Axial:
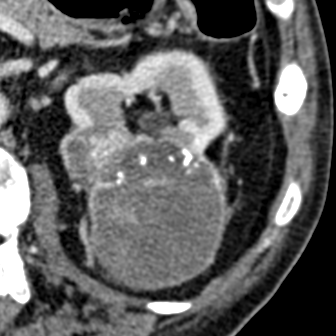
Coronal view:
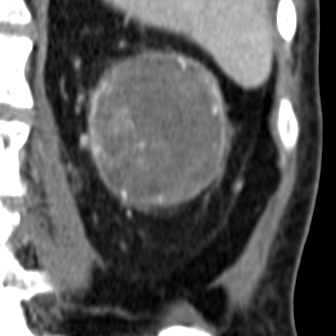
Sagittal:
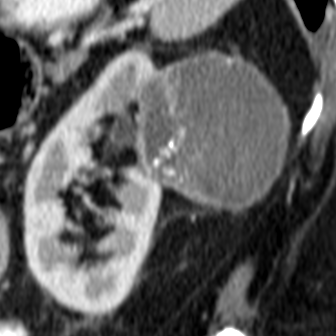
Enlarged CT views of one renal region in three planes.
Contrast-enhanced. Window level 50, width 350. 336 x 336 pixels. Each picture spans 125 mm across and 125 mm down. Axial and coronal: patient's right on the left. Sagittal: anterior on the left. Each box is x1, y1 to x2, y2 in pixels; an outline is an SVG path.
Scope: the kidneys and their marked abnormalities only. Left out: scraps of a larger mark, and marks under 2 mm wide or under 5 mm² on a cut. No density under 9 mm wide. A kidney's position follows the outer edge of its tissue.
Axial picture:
Left kidney tissue: outline M157 52H185L198 58L205 65L216 82V89L220 93L222 99L223 125L220 132L205 149L204 157L201 158L194 150L188 147L177 145L163 138H145L140 135L141 132L159 131L157 130L148 129H159L174 126L170 125L173 117V100L168 94L151 92L149 94L132 96L127 101L128 107L124 111L125 128L117 125H111L109 123H91L77 128L71 114L67 112L65 106L67 92H69L81 81L88 79L90 76H100L102 74L131 76L136 68V64L142 58Z.
73 x 56 mm lesion of the left kidney, outline M90 123H110L112 125L123 127L132 134H138L146 138H164L178 145L189 147L195 150L216 170L222 180L225 198L227 200V225L220 242V250L218 254L203 270L194 276L184 279L167 288L127 287L102 270L98 262L91 254V229L93 227V219L89 210V197L87 195V191L71 179V175L67 170V166L62 156V136L70 130H74Z; attenuation near 50 HU, lower than the kidney tissue beside it (about 90 HU), with spots above 300 HU.
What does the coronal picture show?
No left kidney tissue is outlined on this cut, only the lesion.
The left kidney has a lesion of 60 x 54 mm, outline M148 50L161 53L174 52L184 55L195 62L201 63L214 75L216 79L219 90L223 96L225 105L223 109L227 116V145L224 149V165L220 169V178L215 180L199 195L174 207H134L126 203L122 196L113 194L102 182L100 173L91 157V148L94 143L89 120L93 110L90 102L95 93L94 88L115 63L132 61Z.
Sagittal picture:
Left kidney tissue: outline M133 50L143 51L145 56L153 64L162 69V73L155 80L153 90L143 98L136 99L134 100L136 102H140L142 106L140 108L138 129L133 133L141 140V152L146 156L144 160V165L148 168V173L159 183H164L166 189L162 193L163 202L158 205L154 235L135 284L121 305L112 314L95 321L77 311L62 306L54 300L37 282L27 265V253L25 246V196L27 192V180L34 165L37 153L61 118L106 71L119 55L127 54Z.
Lesion of the left kidney, posterior part, 61 x 57 mm, outline M211 50H215L221 54L239 55L245 62L264 77L267 84L274 89L288 112V139L285 156L281 162L282 170L268 191L256 203L251 204L244 211H227L221 207H201L173 187H168L163 183L156 182L147 173L148 169L143 165L146 157L141 153V141L135 135L139 124V112L142 105L133 100L140 99L149 93L155 85V78L167 67L192 58L198 54H204Z.
Axial x1=60 y1=121 x2=229 y2=290, coronal x1=87 y1=48 x2=230 y2=209 and sagittal x1=131 y1=48 x2=291 y2=213 show the same lesion: left kidney, 62 x 62 x 60 mm (transverse x AP x craniocaudal).